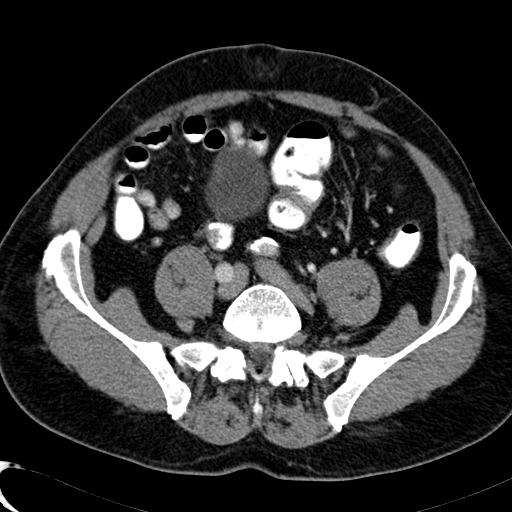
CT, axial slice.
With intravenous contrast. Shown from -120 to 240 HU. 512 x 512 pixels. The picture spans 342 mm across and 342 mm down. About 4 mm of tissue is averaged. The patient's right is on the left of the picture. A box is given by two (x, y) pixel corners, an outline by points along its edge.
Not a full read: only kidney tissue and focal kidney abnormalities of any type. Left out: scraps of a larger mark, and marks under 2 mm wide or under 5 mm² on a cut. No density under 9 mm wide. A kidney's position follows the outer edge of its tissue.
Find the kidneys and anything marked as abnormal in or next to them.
The slice lies below the level of the kidneys, by about 4 cm; no kidney tissue is cut.